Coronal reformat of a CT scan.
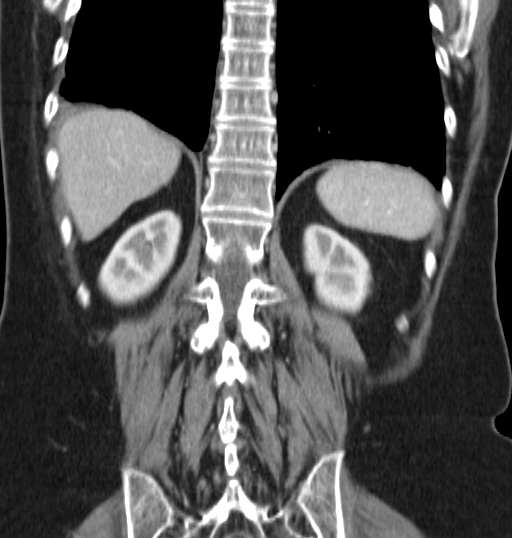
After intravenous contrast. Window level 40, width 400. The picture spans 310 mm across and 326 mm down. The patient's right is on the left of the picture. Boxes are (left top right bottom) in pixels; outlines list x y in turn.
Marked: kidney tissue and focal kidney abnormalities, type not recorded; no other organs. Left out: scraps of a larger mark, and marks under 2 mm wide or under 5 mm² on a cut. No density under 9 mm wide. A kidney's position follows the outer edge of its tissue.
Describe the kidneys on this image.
The right renal parenchyma is at (98 207 182 302). Left kidney (303 221 371 311).
No focal abnormality is marked in either kidney on this image.